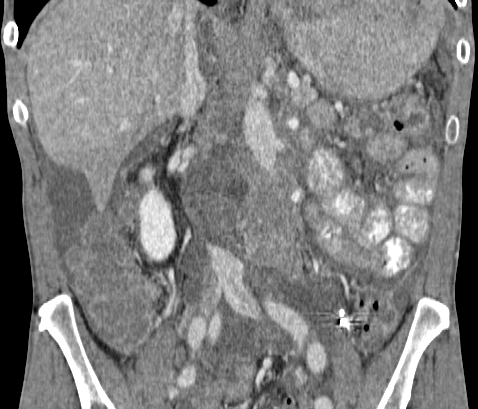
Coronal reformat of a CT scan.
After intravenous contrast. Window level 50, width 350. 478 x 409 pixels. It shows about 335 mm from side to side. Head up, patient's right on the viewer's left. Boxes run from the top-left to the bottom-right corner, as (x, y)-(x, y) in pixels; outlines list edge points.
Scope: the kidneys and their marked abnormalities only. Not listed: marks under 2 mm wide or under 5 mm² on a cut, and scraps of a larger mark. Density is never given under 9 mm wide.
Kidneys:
Right kidney tissue: in two parts, (136, 165)-(154, 182) and outline (150, 193) (157, 193) (160, 199) (167, 206) (170, 217) (173, 222) (173, 229) (175, 232) (175, 239) (173, 241) (172, 248) (165, 257) (161, 257) (159, 259) (153, 257) (147, 250) (142, 237) (142, 205) (146, 197). The left kidney is not seen on this cut.
No lesion is recorded in the right kidney on this cut.